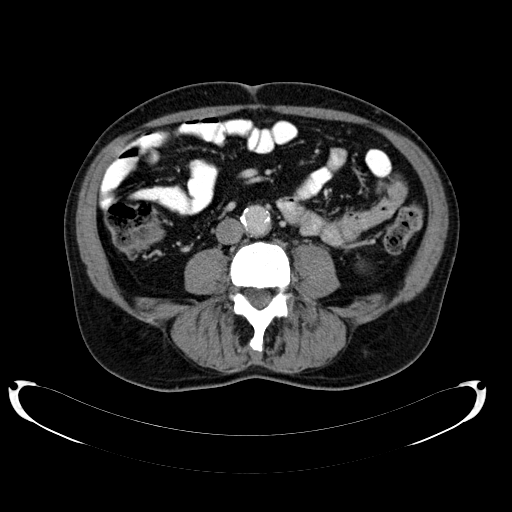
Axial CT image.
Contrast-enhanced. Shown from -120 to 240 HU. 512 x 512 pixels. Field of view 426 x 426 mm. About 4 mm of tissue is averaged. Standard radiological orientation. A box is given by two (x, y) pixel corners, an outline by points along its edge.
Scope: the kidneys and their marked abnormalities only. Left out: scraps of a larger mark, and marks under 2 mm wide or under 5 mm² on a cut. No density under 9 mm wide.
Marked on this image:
No right kidney on this image. On the left, this cut meets only the lesion; it joins the kidney tissue on other slices.
Left renal lesion, at (353, 259)-(371, 275); seen only at its margin on this cut.